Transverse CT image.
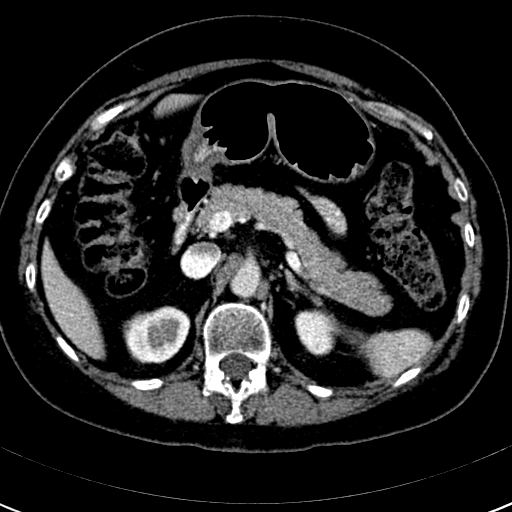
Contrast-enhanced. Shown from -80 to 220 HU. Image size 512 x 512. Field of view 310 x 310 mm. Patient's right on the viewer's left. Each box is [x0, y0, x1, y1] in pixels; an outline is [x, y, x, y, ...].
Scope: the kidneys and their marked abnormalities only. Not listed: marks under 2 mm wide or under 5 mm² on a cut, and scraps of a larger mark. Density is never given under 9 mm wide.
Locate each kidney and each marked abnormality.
Right kidney tissue: outline [162, 307, 179, 309, 187, 316, 189, 320, 189, 330, 187, 338, 177, 352, 171, 355, 166, 360, 155, 363, 142, 361, 130, 351, 125, 340, 125, 331, 127, 327, 140, 316, 150, 315]; the slice crosses its upper third. Left kidney tissue: outline [300, 313, 324, 314, 329, 318, 333, 325, 333, 343, 330, 351, 323, 354, 316, 354, 304, 346, 302, 343, 299, 329, 297, 327, 297, 316]; the slice crosses its upper third.
No focal abnormality is marked in either kidney on this image.